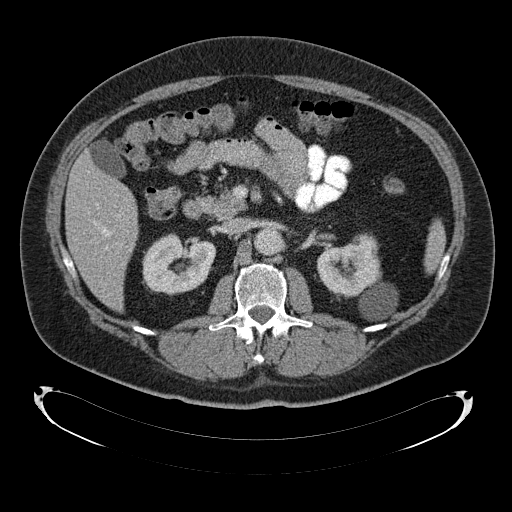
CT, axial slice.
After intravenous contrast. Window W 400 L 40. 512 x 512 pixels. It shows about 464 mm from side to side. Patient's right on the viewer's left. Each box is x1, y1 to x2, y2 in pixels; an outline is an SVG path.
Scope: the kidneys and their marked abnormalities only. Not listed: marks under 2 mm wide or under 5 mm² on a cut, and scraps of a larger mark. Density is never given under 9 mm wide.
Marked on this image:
Right kidney tissue: x1=141 y1=232 x2=218 y2=298. Left kidney tissue: outline M360 234H369L376 240L377 253L381 262L382 277L379 281L370 286H367L360 294L356 296L342 295L334 292L323 283L320 277L317 266L319 257L323 252L329 249L341 247L342 248L344 246H347L353 238Z.
| Finding | Site and notes | Size | Density | Location |
|---|---|---|---|---|
| focal abnormality, left kidney | posterolateral part | 38 x 32 mm | about 0 HU inside, near water density | outline M378 282L392 285L398 292L397 306L395 307V312L392 315H389L387 318L371 321L364 318L360 311L359 299L365 291L370 289L369 286Z |
No focal abnormality is marked in the right kidney on this image.